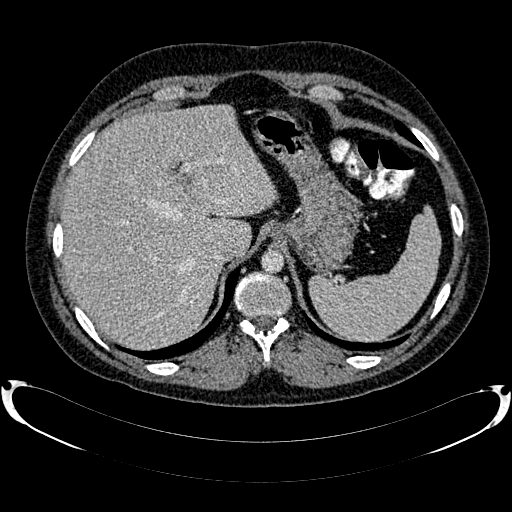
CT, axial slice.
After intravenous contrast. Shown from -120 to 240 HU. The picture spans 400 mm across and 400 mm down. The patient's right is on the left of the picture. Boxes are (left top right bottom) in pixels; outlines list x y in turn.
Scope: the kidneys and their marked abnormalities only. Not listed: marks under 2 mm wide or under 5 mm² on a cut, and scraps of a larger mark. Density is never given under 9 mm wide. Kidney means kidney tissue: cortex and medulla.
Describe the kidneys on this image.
No kidney is on this slice, which lies roughly 5 cm above the level of the kidneys.